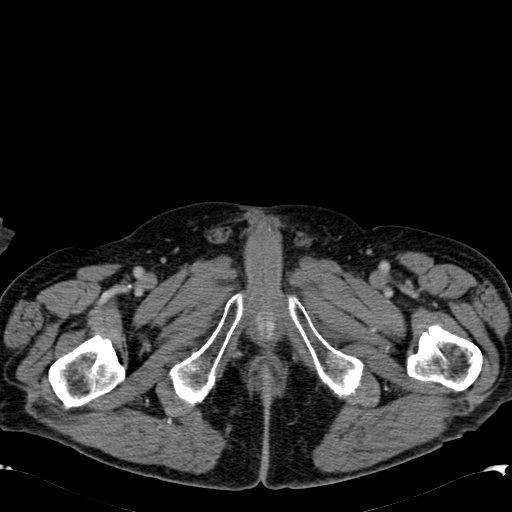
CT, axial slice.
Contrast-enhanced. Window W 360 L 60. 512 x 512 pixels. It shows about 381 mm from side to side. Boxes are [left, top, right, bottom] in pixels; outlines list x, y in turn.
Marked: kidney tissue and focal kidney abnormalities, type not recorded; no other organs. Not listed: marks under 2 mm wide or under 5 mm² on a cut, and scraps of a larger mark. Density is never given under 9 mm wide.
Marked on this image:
The slice lies below the level of the kidneys, by about 25 cm; no kidney tissue is cut.